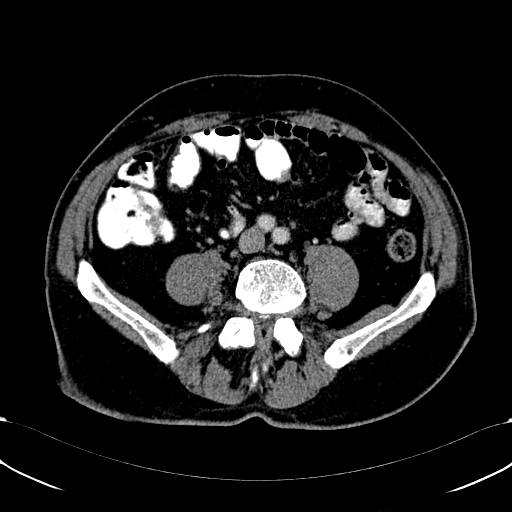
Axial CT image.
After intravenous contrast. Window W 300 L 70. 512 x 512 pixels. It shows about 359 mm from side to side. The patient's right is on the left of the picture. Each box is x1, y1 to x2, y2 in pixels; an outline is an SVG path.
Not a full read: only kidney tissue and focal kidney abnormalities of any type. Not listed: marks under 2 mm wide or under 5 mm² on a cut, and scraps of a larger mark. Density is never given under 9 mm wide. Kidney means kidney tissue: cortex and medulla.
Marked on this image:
The slice lies below the level of the kidneys, by less than 3 cm; no kidney tissue is cut.